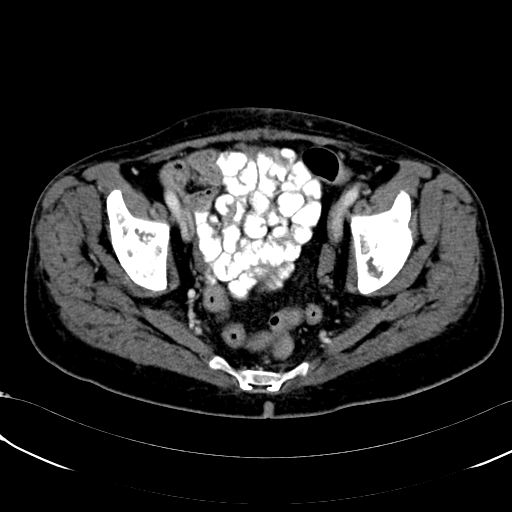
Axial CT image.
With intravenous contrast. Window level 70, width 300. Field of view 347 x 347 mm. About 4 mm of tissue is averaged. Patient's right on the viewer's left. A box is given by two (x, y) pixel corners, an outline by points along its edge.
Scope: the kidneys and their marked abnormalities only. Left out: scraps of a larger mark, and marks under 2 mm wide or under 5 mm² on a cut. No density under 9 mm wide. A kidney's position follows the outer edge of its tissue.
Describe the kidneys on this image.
No kidney is on this slice, which lies about 11 cm below the level of the kidneys.